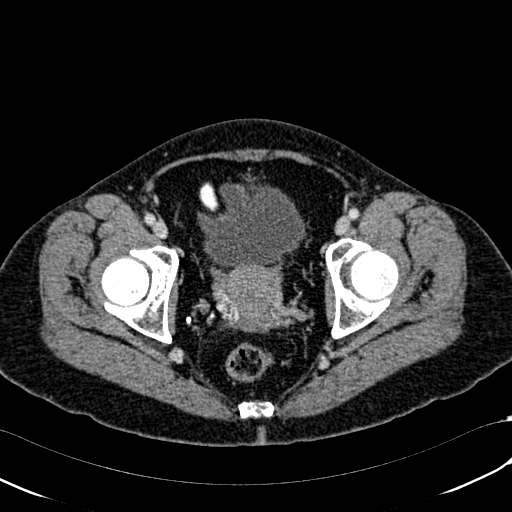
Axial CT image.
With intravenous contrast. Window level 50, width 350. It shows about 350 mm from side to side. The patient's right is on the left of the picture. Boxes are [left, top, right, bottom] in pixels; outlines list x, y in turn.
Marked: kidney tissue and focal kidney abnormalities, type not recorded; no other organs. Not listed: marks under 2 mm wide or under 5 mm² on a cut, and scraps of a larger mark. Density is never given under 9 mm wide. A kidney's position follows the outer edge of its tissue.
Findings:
The slice lies below the level of the kidneys, by about 14 cm; no kidney tissue is cut.